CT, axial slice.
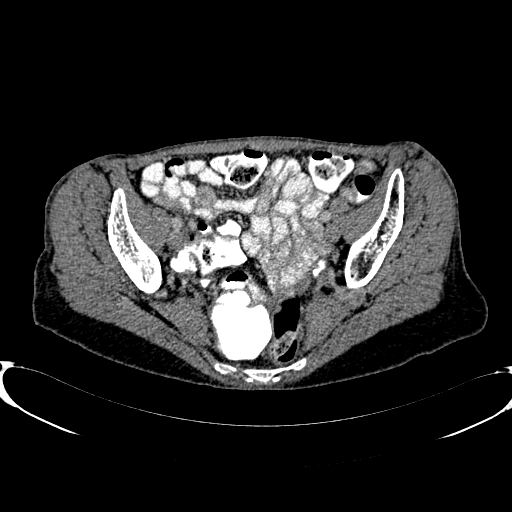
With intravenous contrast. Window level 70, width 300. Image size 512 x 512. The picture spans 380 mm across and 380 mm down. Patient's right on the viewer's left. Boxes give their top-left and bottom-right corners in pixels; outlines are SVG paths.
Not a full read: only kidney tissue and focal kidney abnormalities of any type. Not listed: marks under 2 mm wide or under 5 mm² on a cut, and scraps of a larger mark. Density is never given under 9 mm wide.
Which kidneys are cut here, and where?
This slice is about 9 cm below the level of the kidneys and shows no kidney.
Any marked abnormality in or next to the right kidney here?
No.
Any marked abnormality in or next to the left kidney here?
No.